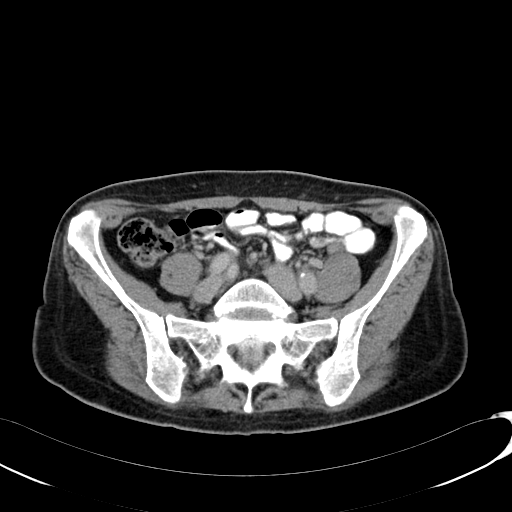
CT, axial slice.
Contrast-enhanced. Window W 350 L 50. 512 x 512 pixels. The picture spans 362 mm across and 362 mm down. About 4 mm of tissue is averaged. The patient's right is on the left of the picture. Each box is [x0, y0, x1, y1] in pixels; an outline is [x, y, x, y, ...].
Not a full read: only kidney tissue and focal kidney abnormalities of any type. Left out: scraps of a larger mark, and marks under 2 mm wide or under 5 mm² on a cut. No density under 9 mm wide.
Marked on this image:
The slice lies below the level of the kidneys, by about 8 cm; no kidney tissue is cut.